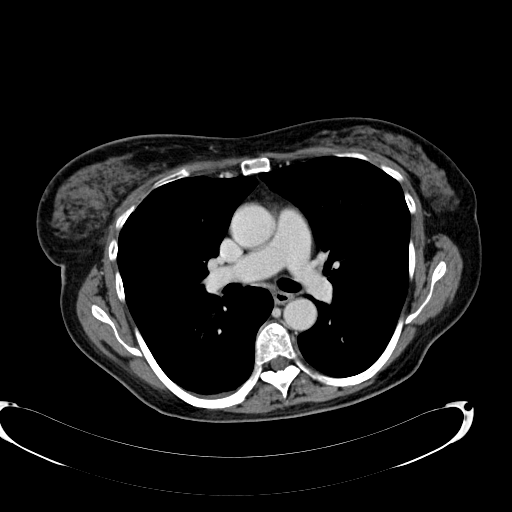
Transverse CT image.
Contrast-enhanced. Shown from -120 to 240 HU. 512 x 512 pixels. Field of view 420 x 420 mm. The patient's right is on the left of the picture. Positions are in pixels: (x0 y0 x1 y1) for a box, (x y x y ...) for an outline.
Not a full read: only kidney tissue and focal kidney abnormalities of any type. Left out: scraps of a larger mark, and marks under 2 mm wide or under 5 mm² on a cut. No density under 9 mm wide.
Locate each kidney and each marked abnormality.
This slice is about 14 cm above the level of the kidneys and shows no kidney.